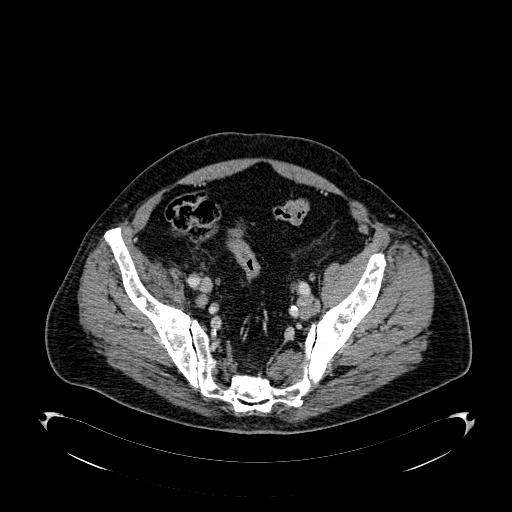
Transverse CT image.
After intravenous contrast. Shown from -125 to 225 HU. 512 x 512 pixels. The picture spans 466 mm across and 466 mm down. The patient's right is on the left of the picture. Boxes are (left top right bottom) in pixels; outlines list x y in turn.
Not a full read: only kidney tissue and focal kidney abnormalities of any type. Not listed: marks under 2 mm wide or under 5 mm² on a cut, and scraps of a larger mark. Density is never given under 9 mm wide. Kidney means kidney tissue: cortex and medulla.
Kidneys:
This slice is roughly 14 cm below the level of the kidneys and shows no kidney.